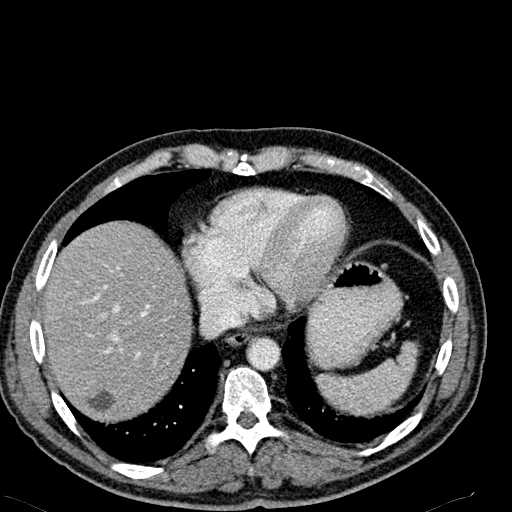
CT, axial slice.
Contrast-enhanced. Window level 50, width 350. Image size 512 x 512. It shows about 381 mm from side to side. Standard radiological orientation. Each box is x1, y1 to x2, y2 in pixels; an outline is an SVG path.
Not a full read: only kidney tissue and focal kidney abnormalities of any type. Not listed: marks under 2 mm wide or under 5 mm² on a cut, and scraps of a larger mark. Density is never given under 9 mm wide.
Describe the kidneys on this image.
The slice lies above the level of the kidneys, by about 7 cm; no kidney tissue is cut.